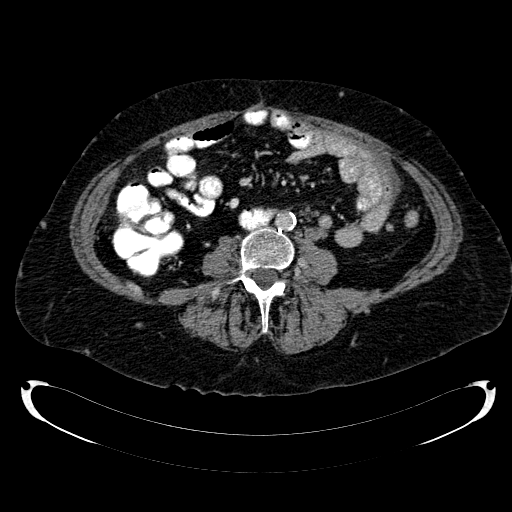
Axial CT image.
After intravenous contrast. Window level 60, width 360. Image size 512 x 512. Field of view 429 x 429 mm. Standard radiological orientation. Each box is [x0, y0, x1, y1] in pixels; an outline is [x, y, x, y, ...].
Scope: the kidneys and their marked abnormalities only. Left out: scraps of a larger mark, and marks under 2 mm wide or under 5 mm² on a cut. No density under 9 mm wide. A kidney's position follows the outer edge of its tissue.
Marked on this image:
This slice is less than 3 cm below the level of the kidney and shows no kidney.